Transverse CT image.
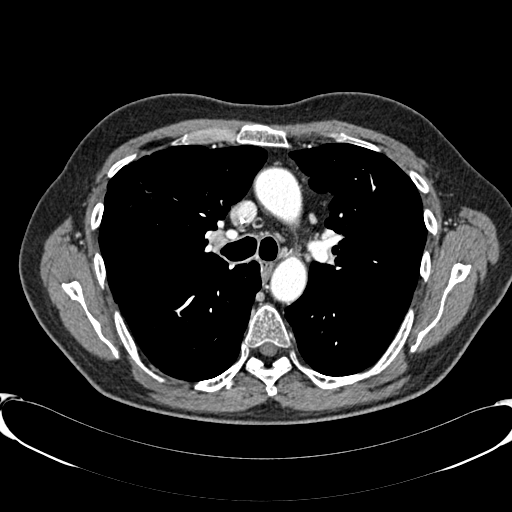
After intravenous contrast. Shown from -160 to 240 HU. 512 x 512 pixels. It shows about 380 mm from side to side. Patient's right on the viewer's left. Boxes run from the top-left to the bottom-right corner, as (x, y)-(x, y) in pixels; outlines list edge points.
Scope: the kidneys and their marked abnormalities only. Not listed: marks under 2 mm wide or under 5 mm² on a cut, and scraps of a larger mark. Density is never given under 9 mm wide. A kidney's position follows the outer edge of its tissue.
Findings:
No kidney is on this slice, which lies about 21 cm above the level of the kidneys.